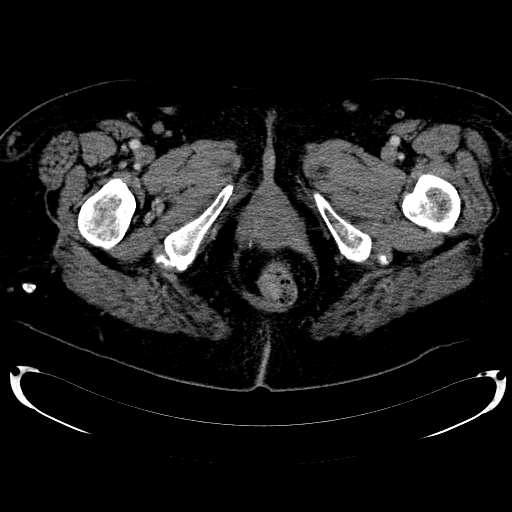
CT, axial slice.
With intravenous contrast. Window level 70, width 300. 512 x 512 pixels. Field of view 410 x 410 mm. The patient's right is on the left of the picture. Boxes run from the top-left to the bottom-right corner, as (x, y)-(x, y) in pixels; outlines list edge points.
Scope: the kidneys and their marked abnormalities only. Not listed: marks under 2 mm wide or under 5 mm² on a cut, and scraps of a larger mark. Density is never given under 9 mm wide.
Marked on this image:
The slice lies below the level of the kidney, by roughly 21 cm; no kidney tissue is cut.